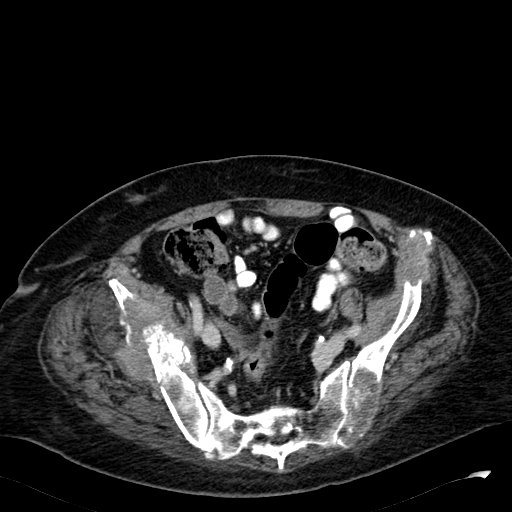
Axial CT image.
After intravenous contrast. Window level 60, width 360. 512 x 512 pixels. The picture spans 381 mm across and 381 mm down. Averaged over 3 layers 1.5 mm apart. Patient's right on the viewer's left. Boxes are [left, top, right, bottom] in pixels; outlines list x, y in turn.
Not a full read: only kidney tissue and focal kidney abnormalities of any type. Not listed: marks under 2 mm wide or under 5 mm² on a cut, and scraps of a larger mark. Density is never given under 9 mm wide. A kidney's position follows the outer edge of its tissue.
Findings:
This slice is about 8 cm below the level of the kidneys and shows no kidney.